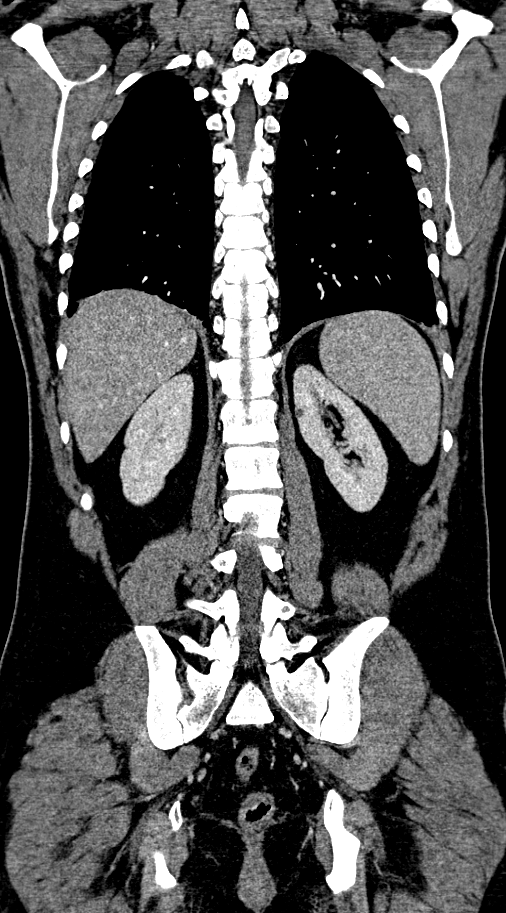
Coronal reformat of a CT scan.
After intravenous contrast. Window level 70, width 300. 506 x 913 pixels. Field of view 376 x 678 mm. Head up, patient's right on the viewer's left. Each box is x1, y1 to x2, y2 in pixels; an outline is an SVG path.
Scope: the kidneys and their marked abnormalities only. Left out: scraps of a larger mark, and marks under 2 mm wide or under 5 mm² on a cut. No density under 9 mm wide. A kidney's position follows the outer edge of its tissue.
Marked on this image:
The right renal parenchyma is at x1=117 y1=372 x2=195 y2=507. The left renal parenchyma is at x1=292 y1=363 x2=390 y2=515.
Lesion of the left kidney, medial upper pole, 7 by 7 mm, at x1=294 y1=407 x2=305 y2=418.
No focal abnormality is marked in the right kidney on this image.